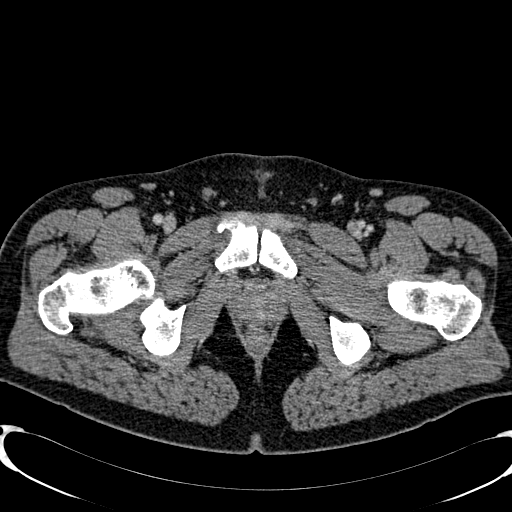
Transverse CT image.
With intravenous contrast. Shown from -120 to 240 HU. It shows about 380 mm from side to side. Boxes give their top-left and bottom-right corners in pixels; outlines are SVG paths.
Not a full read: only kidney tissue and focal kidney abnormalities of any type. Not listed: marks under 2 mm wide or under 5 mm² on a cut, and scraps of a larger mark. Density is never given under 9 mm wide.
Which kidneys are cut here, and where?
No kidney is on this slice, which lies roughly 24 cm below the level of the kidneys.
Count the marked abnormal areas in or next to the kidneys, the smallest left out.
None.